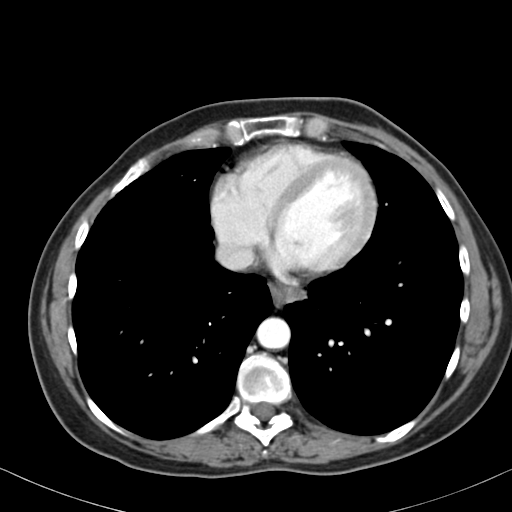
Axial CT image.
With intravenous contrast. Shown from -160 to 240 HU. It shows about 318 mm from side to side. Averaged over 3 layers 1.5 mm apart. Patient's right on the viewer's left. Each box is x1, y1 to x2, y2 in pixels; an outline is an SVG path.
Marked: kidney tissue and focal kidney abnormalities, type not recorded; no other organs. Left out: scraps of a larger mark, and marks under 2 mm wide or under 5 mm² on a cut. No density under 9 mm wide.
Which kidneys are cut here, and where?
No kidney is on this slice, which lies about 8 cm above the level of the kidneys.
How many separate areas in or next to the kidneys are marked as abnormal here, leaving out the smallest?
None.